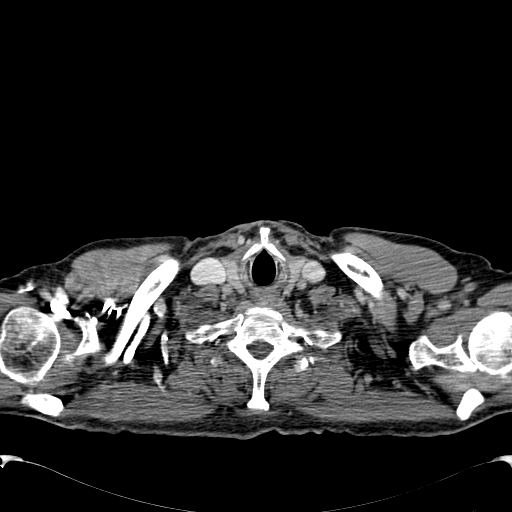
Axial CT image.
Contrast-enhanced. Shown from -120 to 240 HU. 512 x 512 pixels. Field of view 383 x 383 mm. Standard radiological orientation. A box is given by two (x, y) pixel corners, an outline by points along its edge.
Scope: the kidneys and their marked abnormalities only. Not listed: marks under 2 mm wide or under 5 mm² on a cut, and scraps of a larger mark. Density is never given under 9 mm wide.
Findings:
The slice lies above the level of the kidneys, by roughly 26 cm; no kidney tissue is cut.